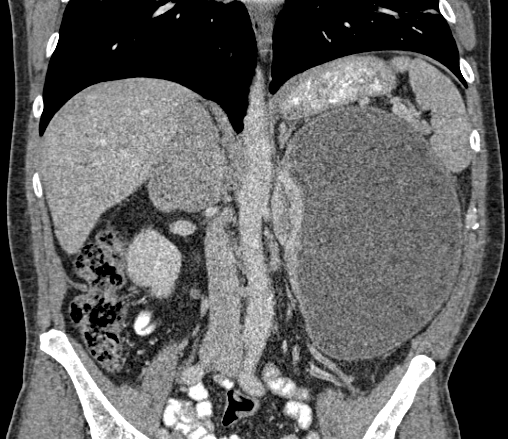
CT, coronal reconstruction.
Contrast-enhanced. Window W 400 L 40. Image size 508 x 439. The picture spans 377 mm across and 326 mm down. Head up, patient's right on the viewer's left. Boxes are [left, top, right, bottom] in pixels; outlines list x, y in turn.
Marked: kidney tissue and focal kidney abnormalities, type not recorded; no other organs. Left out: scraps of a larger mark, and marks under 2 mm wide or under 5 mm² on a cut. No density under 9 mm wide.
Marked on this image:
Right kidney [125, 226, 183, 297]. Left kidney tissue: outline [283, 164, 297, 183, 303, 199, 303, 211, 298, 232, 296, 254, 299, 268, 299, 284, 301, 290, 301, 298, 305, 303, 305, 307, 302, 309, 305, 313, 303, 316, 294, 298, 287, 278, 285, 249, 276, 236, 272, 216, 272, 198, 274, 185, 282, 170].
190 by 138 mm lesion of the left kidney, outline [356, 106, 371, 106, 379, 110, 385, 111, 409, 125, 418, 132, 428, 143, 453, 185, 462, 215, 463, 234, 461, 257, 454, 283, 445, 300, 432, 318, 409, 339, 401, 342, 395, 347, 376, 357, 356, 360, 339, 360, 326, 354, 307, 335, 304, 312, 302, 310, 305, 306, 305, 305, 301, 300, 301, 292, 299, 286, 299, 270, 296, 256, 296, 245, 298, 239, 299, 225, 302, 217, 303, 201, 297, 184, 285, 168, 285, 158, 297, 134, 311, 120, 319, 115, 322, 115, 335, 109]; attenuation near 15 HU, darker than the nearby kidney tissue (about 95 HU).
No lesion is recorded in the right kidney on this cut.